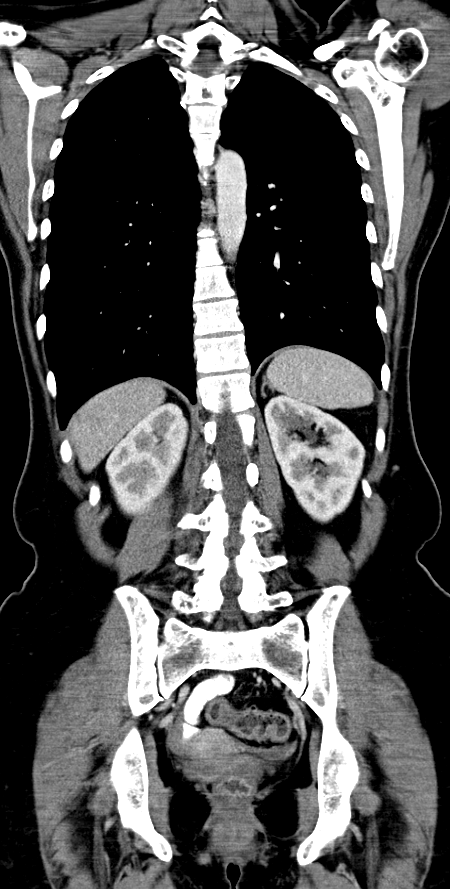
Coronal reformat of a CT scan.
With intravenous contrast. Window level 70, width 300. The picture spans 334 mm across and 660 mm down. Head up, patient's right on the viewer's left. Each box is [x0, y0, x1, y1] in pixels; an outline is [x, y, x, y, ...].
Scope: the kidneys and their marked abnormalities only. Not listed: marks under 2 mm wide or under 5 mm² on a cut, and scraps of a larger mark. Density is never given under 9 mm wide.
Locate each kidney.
Right kidney tissue: outline [166, 404, 175, 404, 183, 412, 185, 419, 187, 435, 183, 442, 183, 448, 180, 453, 180, 458, 166, 486, 159, 492, 153, 503, 141, 510, 129, 511, 121, 504, 113, 488, 113, 485, 110, 481, 106, 470, 107, 461, 111, 454, 118, 447, 120, 442, 135, 427, 155, 409]. Left kidney tissue: outline [279, 396, 287, 396, 313, 406, 337, 419, 359, 440, 364, 449, 365, 456, 361, 470, 358, 475, 354, 493, 346, 507, 332, 518, 316, 518, 310, 515, 302, 506, 294, 490, 289, 485, 284, 476, 282, 468, 277, 459, 265, 420, 265, 409, 267, 405, 270, 401].
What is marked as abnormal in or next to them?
No focal abnormality is marked in either kidney on this image.